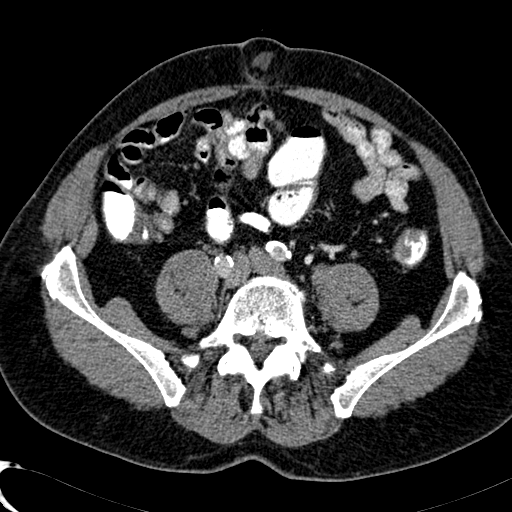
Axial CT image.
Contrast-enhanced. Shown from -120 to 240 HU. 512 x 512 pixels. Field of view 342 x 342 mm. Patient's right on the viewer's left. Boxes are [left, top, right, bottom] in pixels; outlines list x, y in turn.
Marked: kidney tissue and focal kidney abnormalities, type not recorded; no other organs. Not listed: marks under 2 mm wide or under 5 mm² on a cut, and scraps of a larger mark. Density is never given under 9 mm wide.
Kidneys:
This slice is roughly 3 cm below the level of the kidneys and shows no kidney.